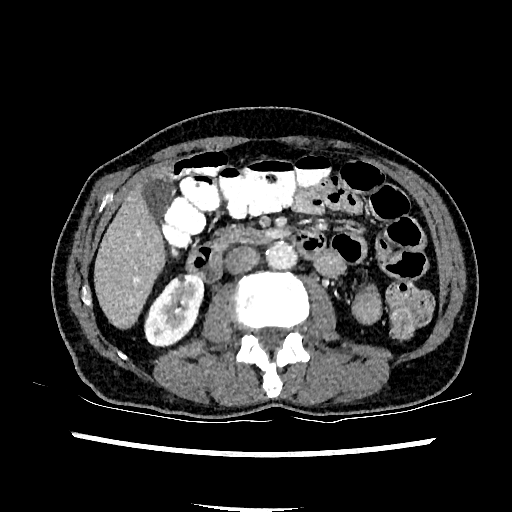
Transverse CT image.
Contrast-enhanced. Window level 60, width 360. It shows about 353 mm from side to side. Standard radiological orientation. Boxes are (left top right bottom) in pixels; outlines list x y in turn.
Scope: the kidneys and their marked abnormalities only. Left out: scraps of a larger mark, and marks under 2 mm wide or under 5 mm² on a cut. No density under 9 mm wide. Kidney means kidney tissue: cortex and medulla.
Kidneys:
The right renal parenchyma is at (143 272 206 347). The left kidney is not seen on this cut.
Right renal focal lesion, at (175 275 186 279); seen only at its margin on this cut.